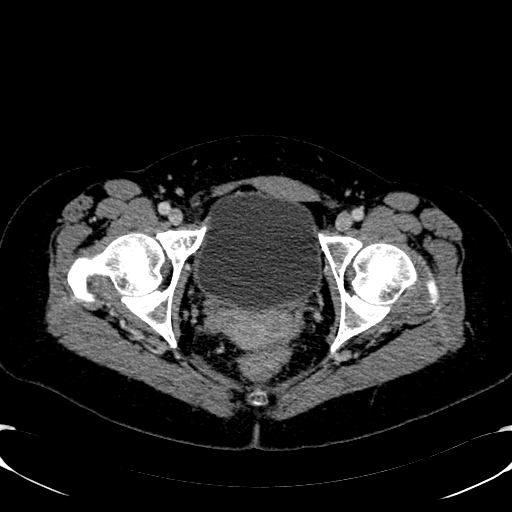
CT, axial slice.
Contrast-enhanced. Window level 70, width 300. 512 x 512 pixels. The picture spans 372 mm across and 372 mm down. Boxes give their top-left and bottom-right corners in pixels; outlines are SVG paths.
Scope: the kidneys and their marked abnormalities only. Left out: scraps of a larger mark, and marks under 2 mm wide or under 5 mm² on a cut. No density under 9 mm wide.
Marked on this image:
The slice lies below the level of the kidneys, by about 15 cm; no kidney tissue is cut.